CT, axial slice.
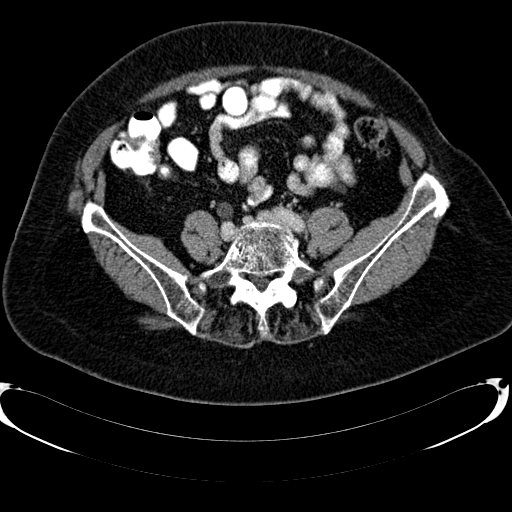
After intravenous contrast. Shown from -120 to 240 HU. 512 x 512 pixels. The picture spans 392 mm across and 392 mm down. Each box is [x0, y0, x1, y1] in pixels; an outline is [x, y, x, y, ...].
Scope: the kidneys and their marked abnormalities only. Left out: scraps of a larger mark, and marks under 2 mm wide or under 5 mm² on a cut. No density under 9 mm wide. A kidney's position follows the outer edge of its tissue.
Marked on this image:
No kidney is on this slice, which lies roughly 5 cm below the level of the kidneys.